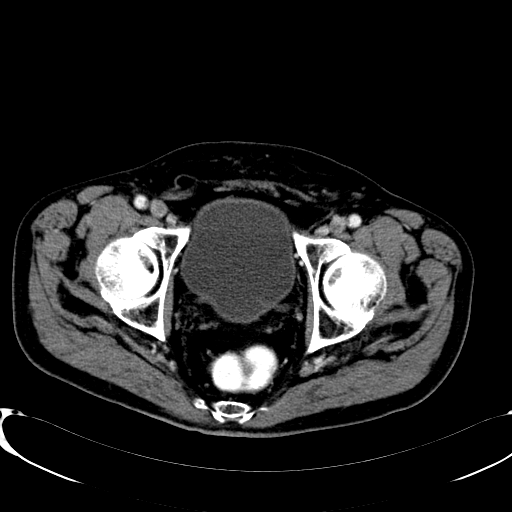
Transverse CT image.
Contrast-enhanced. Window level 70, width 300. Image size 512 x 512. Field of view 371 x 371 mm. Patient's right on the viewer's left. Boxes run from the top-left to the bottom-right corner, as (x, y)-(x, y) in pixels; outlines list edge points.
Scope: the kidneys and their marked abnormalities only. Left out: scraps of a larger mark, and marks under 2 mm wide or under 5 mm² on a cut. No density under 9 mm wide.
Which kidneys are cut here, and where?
No kidney is on this slice, which lies roughly 17 cm below the level of the kidneys.
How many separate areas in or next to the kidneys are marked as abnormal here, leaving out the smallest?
None.